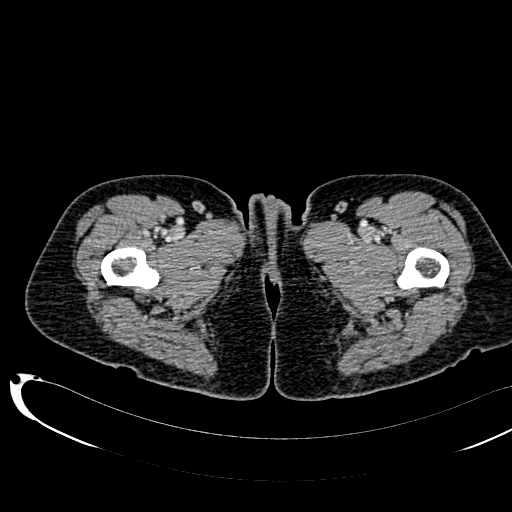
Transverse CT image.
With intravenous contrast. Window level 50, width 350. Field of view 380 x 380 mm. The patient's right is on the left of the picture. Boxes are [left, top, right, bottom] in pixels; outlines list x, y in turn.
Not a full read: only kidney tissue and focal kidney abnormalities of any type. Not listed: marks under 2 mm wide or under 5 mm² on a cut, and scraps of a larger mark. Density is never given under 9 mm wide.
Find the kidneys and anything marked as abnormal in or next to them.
The slice lies below the level of the kidneys, by roughly 24 cm; no kidney tissue is cut.